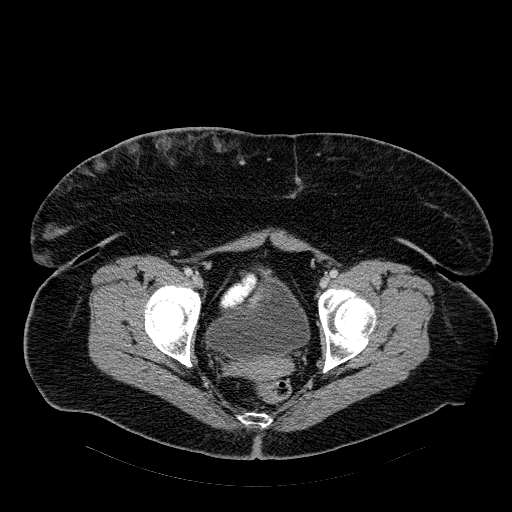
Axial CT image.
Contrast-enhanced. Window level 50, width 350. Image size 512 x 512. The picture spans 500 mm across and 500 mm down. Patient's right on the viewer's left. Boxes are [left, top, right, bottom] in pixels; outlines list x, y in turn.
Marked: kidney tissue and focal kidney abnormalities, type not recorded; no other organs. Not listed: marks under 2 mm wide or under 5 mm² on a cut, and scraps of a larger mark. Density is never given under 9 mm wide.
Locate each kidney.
No kidney is on this slice, which lies about 19 cm below the level of the kidneys.
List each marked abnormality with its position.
None.